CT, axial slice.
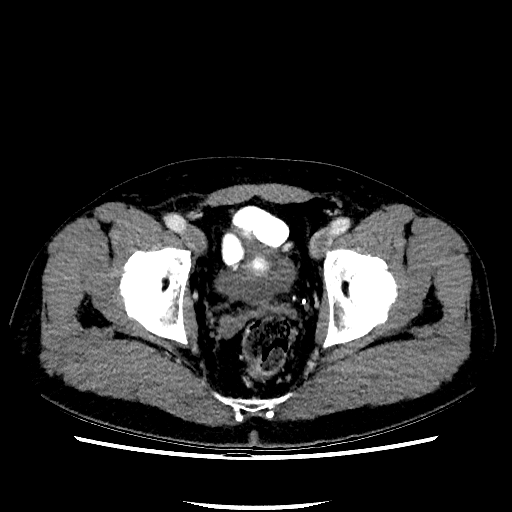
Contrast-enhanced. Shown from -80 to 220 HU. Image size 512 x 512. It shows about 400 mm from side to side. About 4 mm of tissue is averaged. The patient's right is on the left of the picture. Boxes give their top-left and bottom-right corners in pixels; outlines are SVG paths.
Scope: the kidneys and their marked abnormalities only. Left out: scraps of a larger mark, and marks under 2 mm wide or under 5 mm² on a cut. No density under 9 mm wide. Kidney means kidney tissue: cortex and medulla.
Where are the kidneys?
No kidney is on this slice, which lies about 18 cm below the level of the kidneys.
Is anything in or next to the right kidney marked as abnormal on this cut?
No.
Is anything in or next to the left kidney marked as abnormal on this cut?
No.